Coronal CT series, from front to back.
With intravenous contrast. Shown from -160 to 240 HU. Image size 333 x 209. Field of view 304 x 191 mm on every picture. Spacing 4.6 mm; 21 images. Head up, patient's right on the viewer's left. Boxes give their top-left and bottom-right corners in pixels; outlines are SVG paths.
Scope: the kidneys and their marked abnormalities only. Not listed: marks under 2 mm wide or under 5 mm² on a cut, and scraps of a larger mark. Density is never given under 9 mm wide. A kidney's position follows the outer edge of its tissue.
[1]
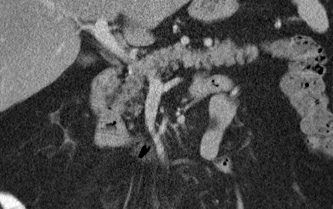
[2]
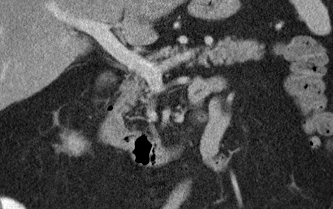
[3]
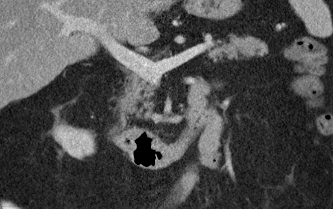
Right kidney: first seen on image 2. On image 2, right kidney x1=64 y1=133 x2=88 y2=156. No lesion is marked on images 1 to 3.
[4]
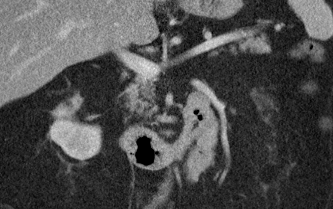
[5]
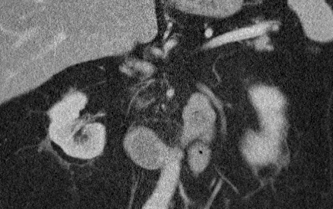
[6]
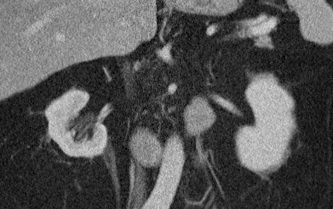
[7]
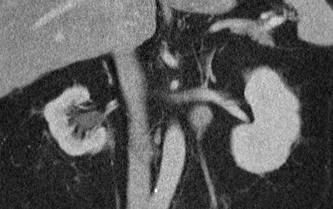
The left kidney comes into view on image 5. Image 4: right kidney x1=47 y1=95 x2=104 y2=163. No lesion is marked on images 4 to 7.
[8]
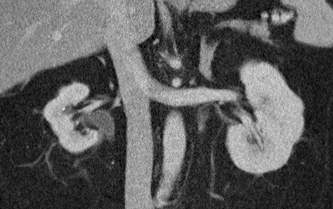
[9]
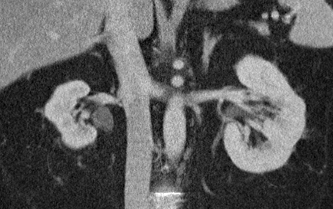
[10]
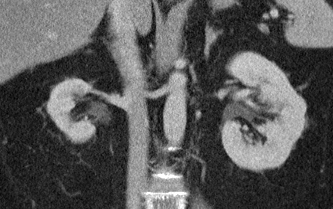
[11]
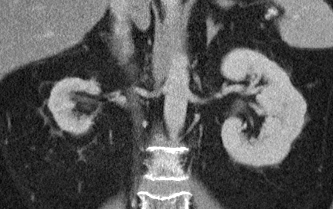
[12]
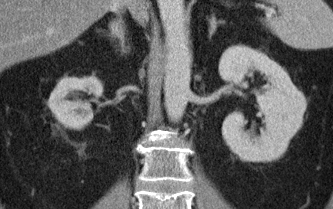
Image 8: right kidney x1=42 y1=81 x2=105 y2=155 and left kidney x1=224 y1=60 x2=306 y2=177. Images 8 to 12: no lesion recorded.
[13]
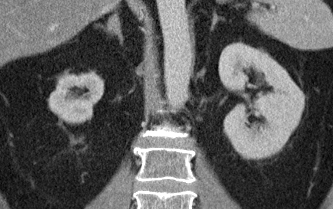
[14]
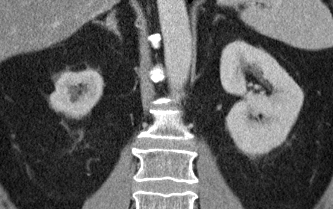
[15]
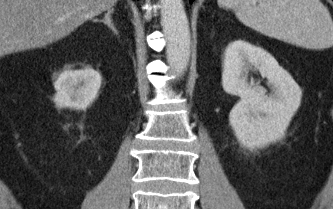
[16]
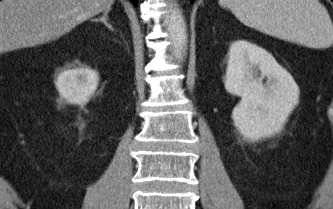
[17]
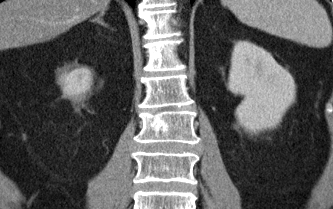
Image 13: right kidney x1=47 y1=70 x2=106 y2=126 and left kidney x1=216 y1=40 x2=307 y2=160. No lesion is marked on images 13 to 17. Right kidney: last seen on image 17.
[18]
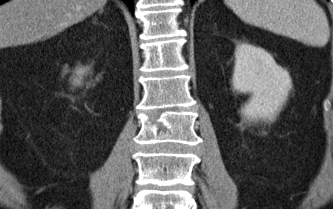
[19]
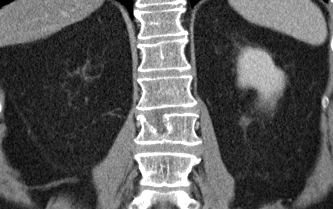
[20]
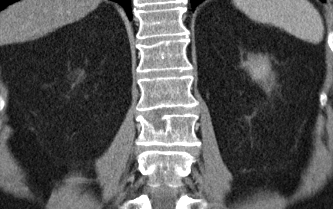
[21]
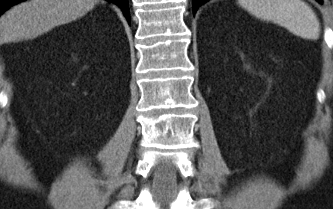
Image 18: left kidney x1=230 y1=41 x2=294 y2=125. Images 18 to 21: no lesion recorded. Left kidney: last seen on image 20.
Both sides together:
Right kidney: about 10.5 cm long, about 100 mL of kidney tissue, no marked lesions.
The left kidney measures about 13.5 cm from pole to pole (tissue volume about 280 mL), with no marked lesions.